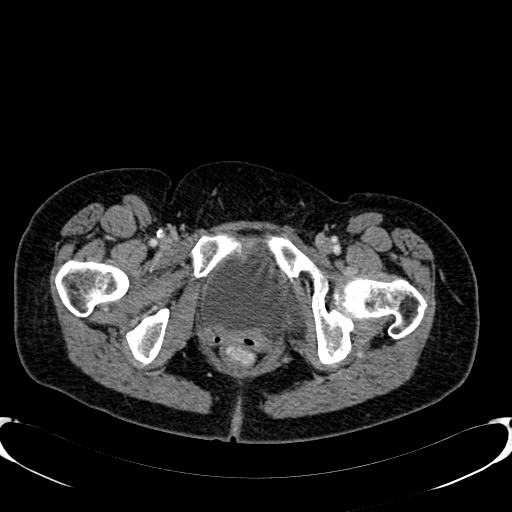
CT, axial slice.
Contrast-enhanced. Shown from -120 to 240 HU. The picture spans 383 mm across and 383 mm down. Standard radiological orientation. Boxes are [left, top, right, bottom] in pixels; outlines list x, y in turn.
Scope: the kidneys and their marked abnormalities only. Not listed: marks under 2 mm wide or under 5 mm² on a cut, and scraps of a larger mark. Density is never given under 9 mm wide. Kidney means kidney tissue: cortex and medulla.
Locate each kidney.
This slice is roughly 18 cm below the level of the kidneys and shows no kidney.
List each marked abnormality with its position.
None.